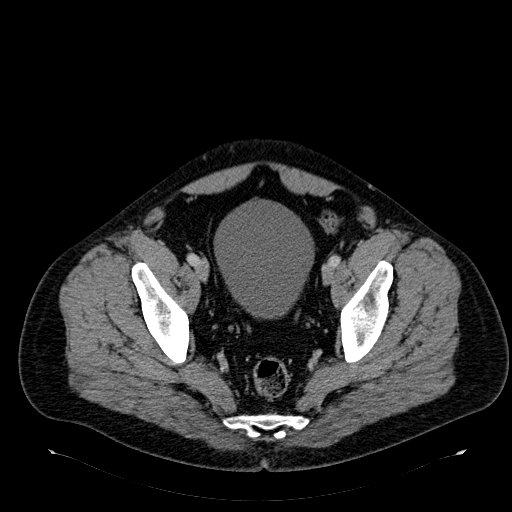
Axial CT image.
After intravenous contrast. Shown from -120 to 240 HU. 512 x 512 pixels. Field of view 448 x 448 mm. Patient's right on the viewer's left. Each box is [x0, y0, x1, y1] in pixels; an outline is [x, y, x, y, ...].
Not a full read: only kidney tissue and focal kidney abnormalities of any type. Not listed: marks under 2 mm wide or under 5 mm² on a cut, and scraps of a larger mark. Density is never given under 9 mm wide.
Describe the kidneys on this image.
This slice is roughly 16 cm below the level of the kidneys and shows no kidney.